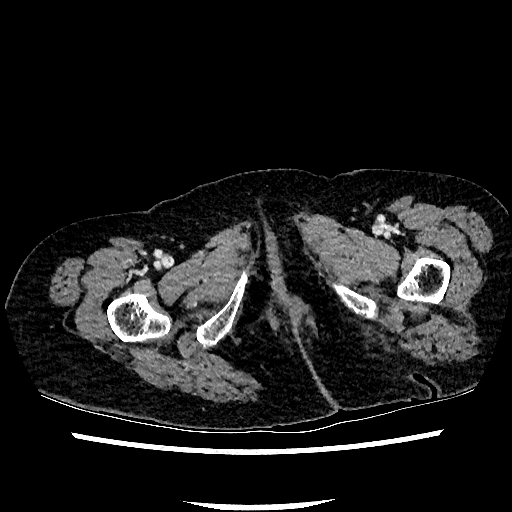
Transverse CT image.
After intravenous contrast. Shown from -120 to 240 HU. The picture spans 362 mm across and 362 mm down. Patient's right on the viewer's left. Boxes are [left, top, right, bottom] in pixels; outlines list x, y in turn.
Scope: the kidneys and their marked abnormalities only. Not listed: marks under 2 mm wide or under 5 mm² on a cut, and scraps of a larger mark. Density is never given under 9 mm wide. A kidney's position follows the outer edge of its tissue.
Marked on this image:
This slice is roughly 21 cm below the level of the kidneys and shows no kidney.